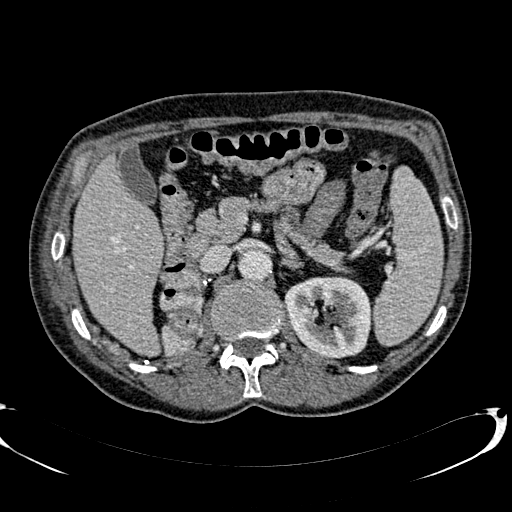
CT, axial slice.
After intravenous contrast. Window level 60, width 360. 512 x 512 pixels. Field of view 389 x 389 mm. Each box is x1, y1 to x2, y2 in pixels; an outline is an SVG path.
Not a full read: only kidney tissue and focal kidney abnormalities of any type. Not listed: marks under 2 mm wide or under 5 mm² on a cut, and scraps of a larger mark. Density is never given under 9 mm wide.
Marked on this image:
The right renal fossa holds no kidney. Left kidney tissue: outline M313 278H342L351 280L352 282L357 283L359 286H361L362 289L366 292L370 301L371 325L369 336L367 337L366 346L363 348L361 353L355 355H348L344 358L322 357L315 351L309 349L297 336L294 327L292 326L290 316L288 315L286 294L287 291L296 284L306 282L307 280Z.
The left kidney shows no marked lesion here.